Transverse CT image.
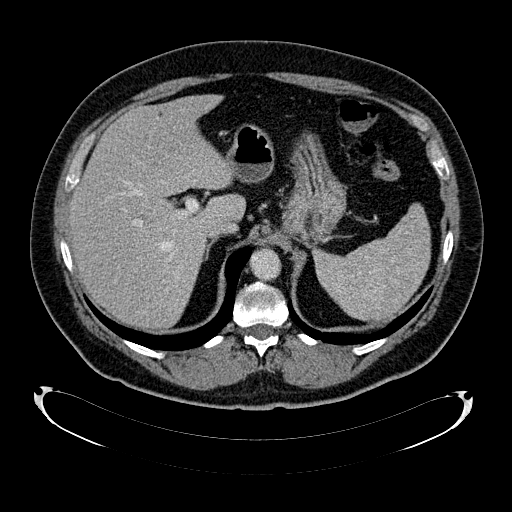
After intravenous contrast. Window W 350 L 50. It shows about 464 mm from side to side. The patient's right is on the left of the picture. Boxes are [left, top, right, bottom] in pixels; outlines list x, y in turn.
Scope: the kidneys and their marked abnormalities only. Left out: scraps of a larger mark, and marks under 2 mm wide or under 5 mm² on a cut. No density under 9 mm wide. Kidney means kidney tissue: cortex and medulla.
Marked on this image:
No kidney is on this slice, which lies less than 3 cm above the level of the kidneys.